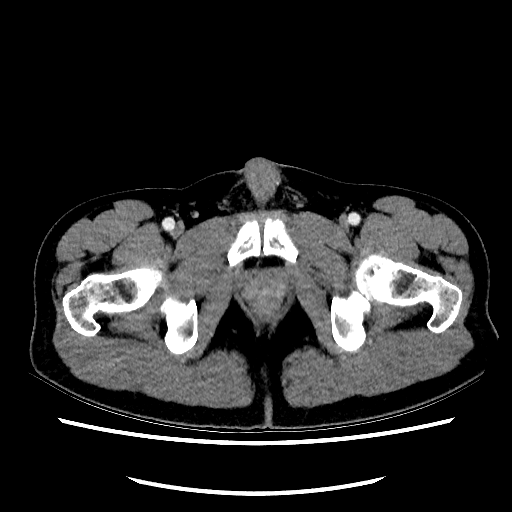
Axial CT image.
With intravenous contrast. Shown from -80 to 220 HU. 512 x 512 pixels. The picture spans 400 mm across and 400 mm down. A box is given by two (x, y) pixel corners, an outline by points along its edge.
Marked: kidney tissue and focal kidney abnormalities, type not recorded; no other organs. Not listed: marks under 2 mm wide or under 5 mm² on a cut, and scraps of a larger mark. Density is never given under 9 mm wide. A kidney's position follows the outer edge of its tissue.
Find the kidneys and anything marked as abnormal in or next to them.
No kidney is on this slice, which lies roughly 21 cm below the level of the kidneys.